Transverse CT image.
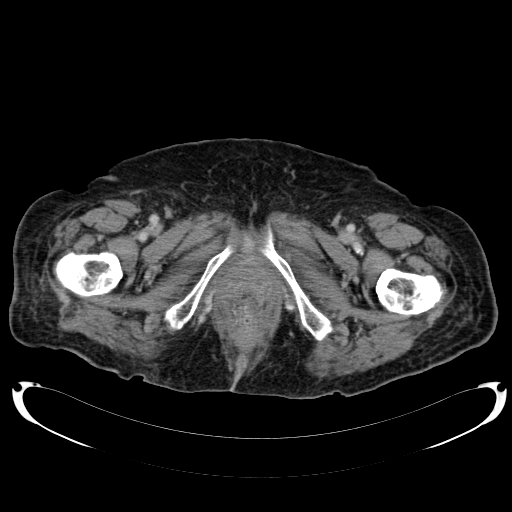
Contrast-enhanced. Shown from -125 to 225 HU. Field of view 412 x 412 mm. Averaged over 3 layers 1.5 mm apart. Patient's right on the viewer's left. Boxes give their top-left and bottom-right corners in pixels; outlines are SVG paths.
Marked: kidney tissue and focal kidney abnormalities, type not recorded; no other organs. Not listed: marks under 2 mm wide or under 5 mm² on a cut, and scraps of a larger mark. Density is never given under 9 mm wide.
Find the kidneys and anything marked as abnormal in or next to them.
This slice is about 21 cm below the level of the kidneys and shows no kidney.